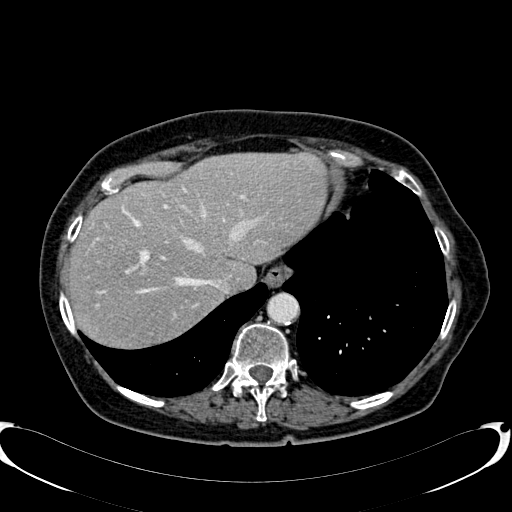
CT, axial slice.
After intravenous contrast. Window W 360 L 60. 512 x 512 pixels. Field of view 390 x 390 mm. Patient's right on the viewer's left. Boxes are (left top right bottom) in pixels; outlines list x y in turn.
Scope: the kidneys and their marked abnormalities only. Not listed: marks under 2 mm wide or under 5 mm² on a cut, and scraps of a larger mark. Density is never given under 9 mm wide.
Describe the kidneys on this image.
This slice is roughly 4 cm above the level of the kidney and shows no kidney.